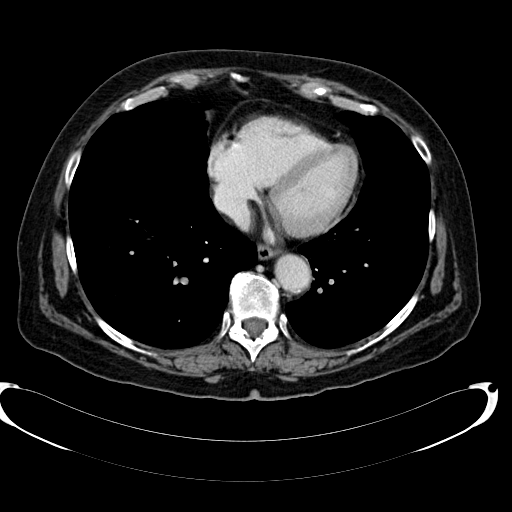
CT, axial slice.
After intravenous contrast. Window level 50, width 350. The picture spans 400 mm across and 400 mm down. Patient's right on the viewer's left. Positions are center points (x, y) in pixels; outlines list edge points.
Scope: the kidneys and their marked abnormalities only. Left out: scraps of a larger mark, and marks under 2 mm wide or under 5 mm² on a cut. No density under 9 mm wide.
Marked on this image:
The slice lies above the level of the kidneys, by roughly 9 cm; no kidney tissue is cut.